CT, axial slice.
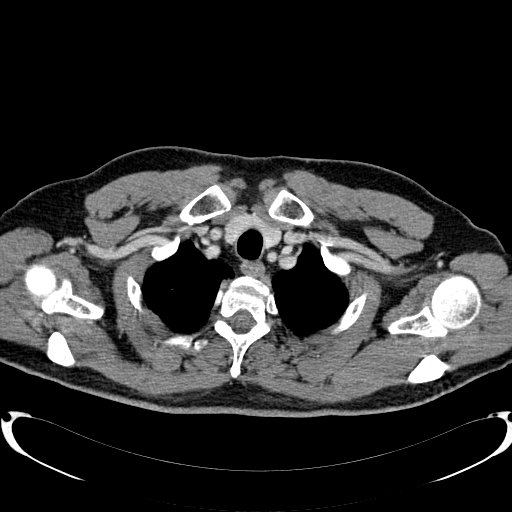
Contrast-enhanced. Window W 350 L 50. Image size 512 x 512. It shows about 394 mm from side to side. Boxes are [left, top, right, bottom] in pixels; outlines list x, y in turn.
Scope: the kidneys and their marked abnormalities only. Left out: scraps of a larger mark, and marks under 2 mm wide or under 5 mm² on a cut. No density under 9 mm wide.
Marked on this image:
The slice lies above the level of the kidneys, by about 24 cm; no kidney tissue is cut.